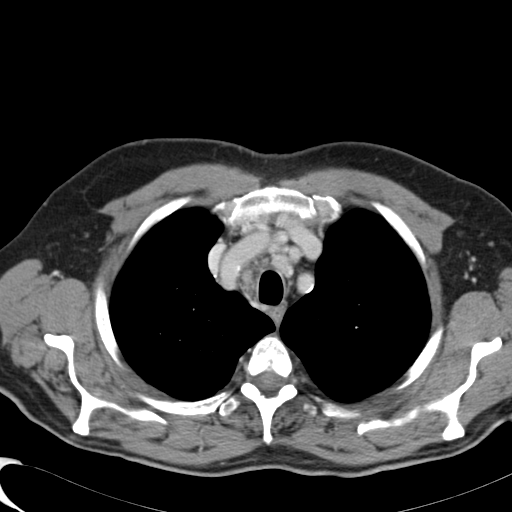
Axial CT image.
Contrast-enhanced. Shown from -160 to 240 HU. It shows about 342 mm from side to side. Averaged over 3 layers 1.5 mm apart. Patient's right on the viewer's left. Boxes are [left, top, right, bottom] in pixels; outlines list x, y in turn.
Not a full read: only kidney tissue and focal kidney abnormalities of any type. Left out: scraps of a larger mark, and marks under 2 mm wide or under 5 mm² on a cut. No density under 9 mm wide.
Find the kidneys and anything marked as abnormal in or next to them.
No kidney is on this slice, which lies roughly 23 cm above the level of the kidneys.